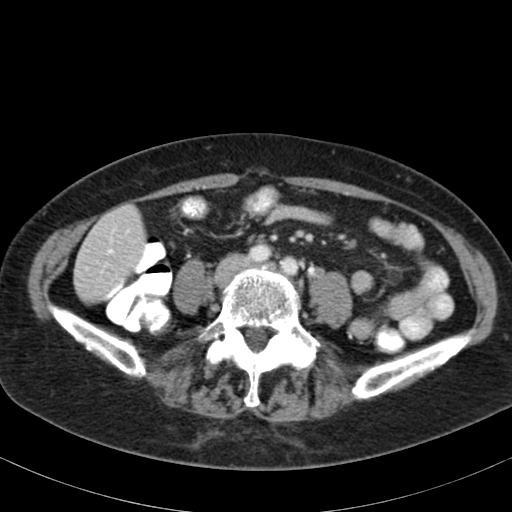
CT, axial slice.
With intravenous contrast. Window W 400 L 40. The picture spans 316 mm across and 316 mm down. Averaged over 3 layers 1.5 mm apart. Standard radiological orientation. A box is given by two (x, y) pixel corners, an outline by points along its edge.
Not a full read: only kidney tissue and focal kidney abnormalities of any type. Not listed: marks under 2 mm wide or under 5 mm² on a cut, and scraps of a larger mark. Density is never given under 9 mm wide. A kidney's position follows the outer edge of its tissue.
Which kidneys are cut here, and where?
The slice lies below the level of the kidneys, by roughly 4 cm; no kidney tissue is cut.
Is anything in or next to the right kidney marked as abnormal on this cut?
No.
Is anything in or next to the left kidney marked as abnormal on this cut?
No.